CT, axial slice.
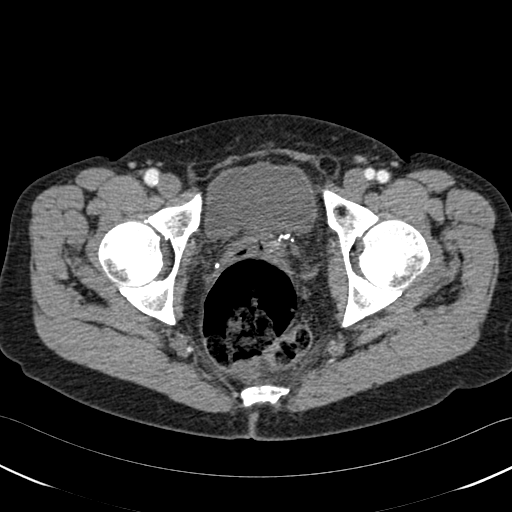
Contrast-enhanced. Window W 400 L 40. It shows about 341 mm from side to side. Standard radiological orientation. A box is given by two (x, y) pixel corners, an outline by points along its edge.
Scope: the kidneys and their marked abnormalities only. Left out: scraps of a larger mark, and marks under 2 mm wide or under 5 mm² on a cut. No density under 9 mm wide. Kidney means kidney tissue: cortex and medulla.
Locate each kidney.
No kidney is on this slice, which lies about 18 cm below the level of the kidneys.
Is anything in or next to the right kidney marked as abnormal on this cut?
No.
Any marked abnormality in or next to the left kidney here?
No.